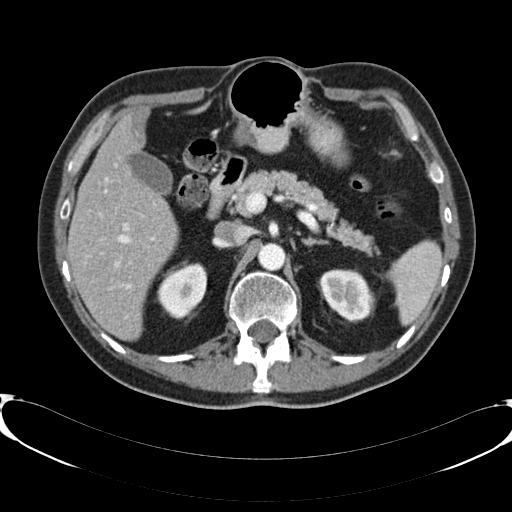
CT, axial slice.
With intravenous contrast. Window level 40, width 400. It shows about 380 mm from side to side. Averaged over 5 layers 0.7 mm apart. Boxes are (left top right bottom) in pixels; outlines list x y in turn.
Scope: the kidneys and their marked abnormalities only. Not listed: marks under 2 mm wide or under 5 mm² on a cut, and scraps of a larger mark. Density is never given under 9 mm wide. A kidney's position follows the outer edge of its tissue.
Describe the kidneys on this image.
Right kidney (157 262 208 319); the slice crosses its upper pole. Left kidney (319 267 377 323), at the level of its upper pole.
No focal abnormality is marked in either kidney on this image.